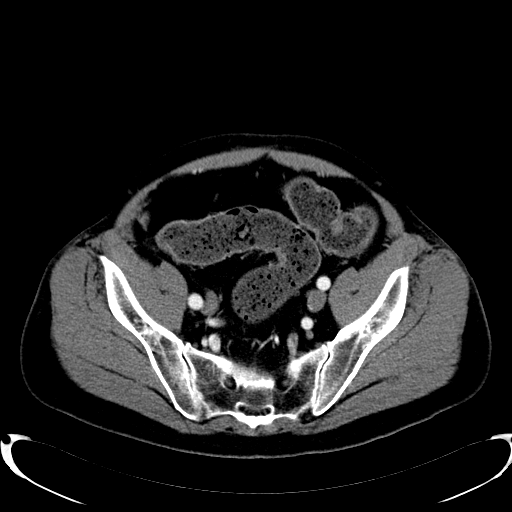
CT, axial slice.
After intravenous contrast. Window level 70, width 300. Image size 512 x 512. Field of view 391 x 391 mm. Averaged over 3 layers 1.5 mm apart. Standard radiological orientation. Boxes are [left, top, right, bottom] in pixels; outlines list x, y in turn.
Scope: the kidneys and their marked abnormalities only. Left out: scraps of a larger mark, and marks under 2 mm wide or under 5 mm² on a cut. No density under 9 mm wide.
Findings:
No kidney is on this slice, which lies roughly 9 cm below the level of the kidney.